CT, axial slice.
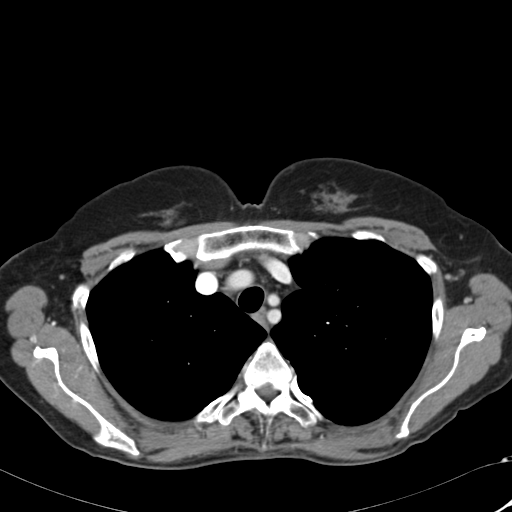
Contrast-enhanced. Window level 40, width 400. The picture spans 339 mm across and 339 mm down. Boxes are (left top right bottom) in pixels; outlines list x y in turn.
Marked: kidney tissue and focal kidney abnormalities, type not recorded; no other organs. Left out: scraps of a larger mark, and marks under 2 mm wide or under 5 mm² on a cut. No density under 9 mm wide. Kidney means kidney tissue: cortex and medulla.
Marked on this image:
The slice lies above the level of the kidney, by roughly 22 cm; no kidney tissue is cut.